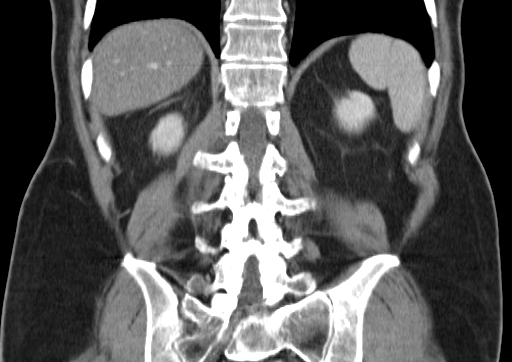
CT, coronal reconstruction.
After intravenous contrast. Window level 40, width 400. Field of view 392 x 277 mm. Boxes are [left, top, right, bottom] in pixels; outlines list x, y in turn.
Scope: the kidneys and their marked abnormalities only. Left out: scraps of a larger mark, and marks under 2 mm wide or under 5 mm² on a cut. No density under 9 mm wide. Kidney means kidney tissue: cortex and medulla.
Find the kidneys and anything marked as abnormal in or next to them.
The right renal parenchyma is at [148, 112, 186, 155]. Left kidney tissue: [332, 88, 377, 133].
No lesion is recorded in either kidney on this cut.